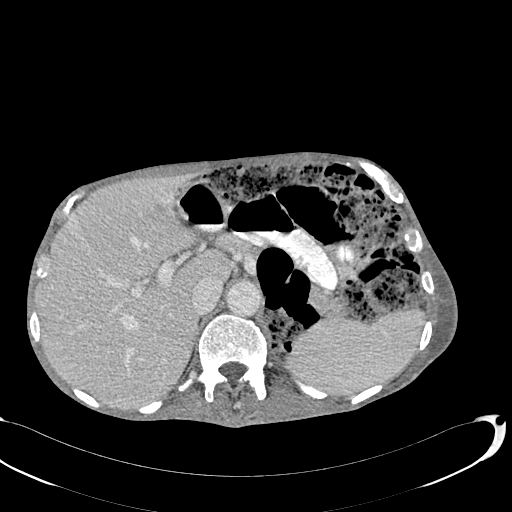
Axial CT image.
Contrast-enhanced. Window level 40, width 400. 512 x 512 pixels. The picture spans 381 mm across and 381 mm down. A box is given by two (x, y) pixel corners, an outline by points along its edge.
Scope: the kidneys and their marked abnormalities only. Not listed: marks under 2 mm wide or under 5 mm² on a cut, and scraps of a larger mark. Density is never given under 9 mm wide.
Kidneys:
This slice is about 3 cm above the level of the kidney and shows no kidney.